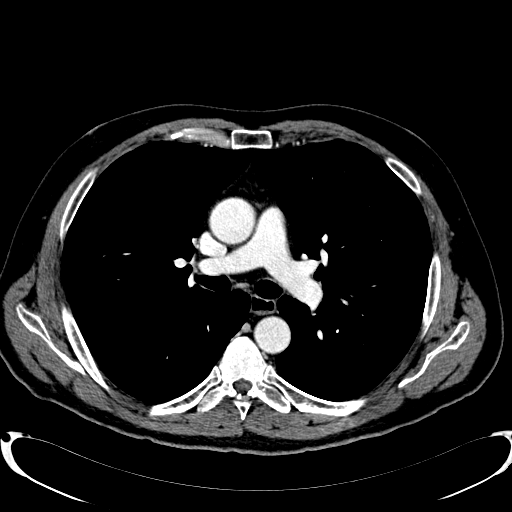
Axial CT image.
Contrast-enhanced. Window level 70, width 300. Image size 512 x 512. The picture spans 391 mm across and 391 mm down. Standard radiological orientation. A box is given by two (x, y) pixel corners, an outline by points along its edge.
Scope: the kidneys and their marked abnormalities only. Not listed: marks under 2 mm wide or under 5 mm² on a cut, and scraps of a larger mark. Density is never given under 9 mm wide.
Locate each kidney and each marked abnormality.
This slice is about 18 cm above the level of the kidney and shows no kidney.